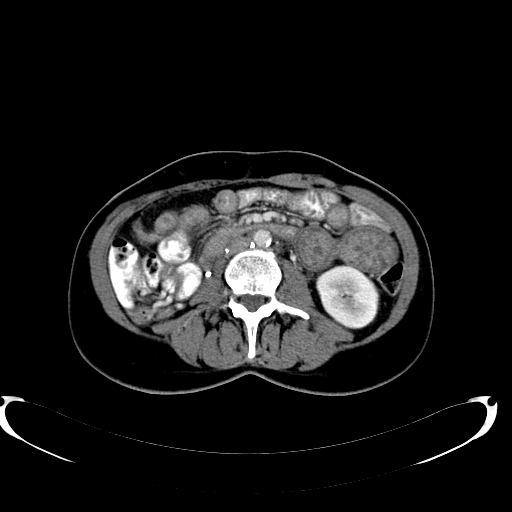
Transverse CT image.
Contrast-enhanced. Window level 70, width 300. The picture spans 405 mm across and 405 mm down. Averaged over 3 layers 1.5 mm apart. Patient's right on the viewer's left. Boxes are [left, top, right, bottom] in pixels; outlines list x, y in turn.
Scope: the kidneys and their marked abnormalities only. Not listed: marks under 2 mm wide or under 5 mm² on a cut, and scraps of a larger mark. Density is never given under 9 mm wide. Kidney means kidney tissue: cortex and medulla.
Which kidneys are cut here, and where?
The right kidney is not seen on this cut. Left kidney tissue: [315, 265, 380, 330]; the slice crosses its lower pole.
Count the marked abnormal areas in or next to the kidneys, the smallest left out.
None.
The left kidney shows no marked focal abnormality here.